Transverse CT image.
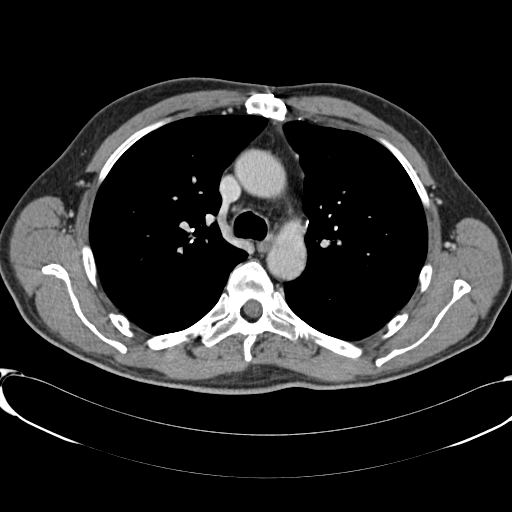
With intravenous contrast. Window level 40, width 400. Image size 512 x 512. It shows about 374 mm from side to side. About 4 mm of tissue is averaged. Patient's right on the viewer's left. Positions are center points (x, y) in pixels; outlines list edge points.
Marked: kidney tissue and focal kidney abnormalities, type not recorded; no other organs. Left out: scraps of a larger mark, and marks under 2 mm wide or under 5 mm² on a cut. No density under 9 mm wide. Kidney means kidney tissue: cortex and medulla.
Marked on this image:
The slice lies above the level of the kidneys, by roughly 17 cm; no kidney tissue is cut.